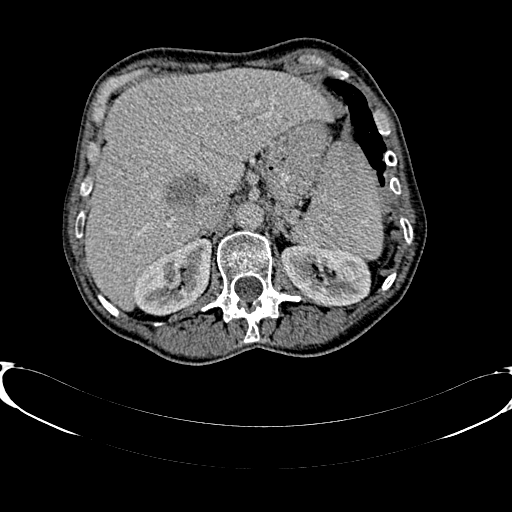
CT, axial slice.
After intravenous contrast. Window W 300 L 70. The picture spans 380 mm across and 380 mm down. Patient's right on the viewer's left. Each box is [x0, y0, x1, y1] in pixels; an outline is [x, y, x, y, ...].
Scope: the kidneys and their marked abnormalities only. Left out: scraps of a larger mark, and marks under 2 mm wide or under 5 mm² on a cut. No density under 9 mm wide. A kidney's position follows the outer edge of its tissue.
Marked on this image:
Right kidney tissue: outline [197, 238, 205, 238, 212, 245, 212, 251, 210, 254, 209, 282, 202, 294, 194, 303, 192, 303, 186, 309, 176, 311, 172, 314, 152, 315, 147, 314, 145, 311, 141, 310, 133, 300, 133, 290, 135, 289, 137, 278, 159, 257, 166, 255, 167, 253, 174, 251, 175, 249, 180, 248, 183, 245, 190, 243, 191, 241, 196, 240], cut through its upper third. Left kidney tissue: outline [294, 246, 308, 246, 323, 248, 327, 250, 338, 250, 360, 259, 367, 265, 370, 271, 370, 290, 368, 294, 360, 302, 348, 306, 326, 306, 318, 304, 311, 300, 295, 285, 289, 274, 286, 272, 286, 269, 284, 269, 282, 253, 285, 249], at the level of its upper third.
No focal lesion is recorded in either kidney on this cut.